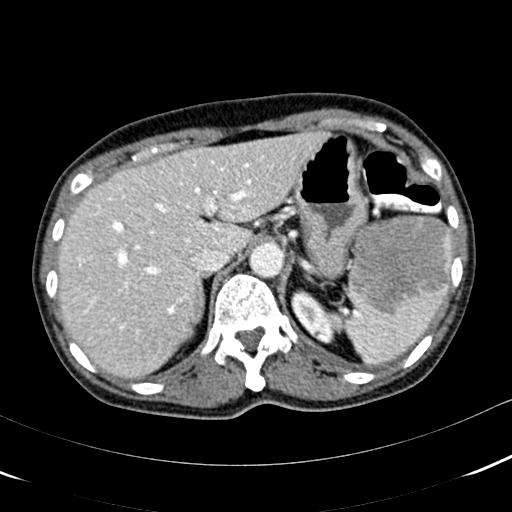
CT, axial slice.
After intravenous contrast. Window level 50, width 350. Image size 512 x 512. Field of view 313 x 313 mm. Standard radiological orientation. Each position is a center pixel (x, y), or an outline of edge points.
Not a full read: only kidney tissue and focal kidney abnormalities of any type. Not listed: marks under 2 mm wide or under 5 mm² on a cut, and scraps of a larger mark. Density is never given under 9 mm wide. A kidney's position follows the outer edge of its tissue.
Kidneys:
This cut lies at the very end of the right kidney. Left kidney tissue: outline (298, 291) (306, 291) (307, 293) (311, 294) (313, 298) (316, 298) (326, 308) (326, 312) (332, 321) (332, 326) (335, 333) (332, 342) (322, 342) (321, 340) (317, 339) (317, 336) (321, 333) (318, 331) (312, 333) (310, 330) (306, 329) (299, 321) (293, 309) (294, 293) (297, 293); the slice crosses its upper third.
- Left renal abnormality, at center (317, 333); smaller than 5 mm in this plane.